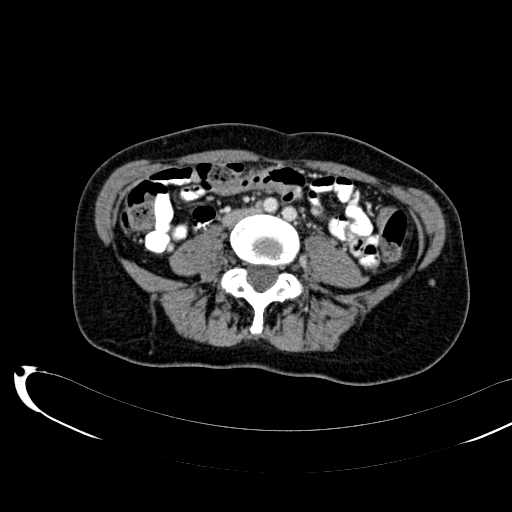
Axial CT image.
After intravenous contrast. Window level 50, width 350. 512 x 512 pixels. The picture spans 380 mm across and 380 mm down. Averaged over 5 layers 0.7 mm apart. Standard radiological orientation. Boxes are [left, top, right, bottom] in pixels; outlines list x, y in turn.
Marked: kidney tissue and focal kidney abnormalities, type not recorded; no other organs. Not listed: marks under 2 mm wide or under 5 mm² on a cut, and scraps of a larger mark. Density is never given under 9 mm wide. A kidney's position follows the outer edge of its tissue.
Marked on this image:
This slice is about 3 cm below the level of the kidneys and shows no kidney.